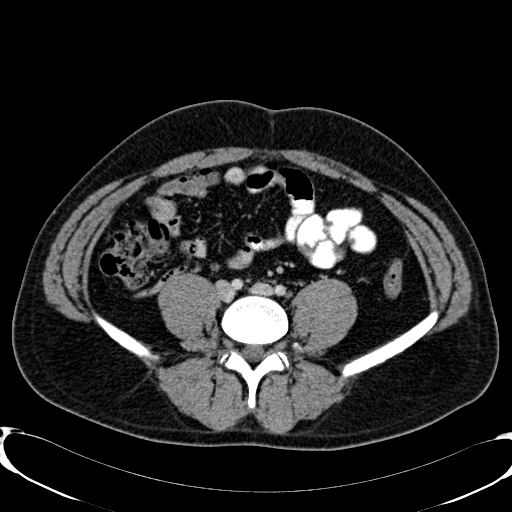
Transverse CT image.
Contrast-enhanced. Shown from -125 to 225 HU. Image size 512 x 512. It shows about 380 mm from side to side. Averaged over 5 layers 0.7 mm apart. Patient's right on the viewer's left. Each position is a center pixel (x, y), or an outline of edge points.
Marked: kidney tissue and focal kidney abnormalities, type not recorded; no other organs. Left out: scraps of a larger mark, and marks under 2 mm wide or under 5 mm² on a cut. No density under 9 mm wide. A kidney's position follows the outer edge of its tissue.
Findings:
The slice lies below the level of the kidneys, by roughly 8 cm; no kidney tissue is cut.